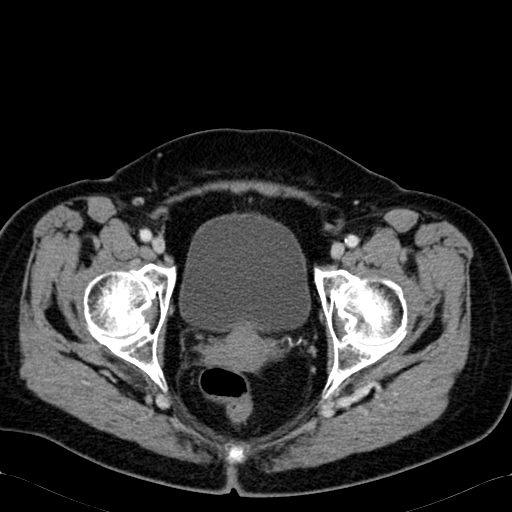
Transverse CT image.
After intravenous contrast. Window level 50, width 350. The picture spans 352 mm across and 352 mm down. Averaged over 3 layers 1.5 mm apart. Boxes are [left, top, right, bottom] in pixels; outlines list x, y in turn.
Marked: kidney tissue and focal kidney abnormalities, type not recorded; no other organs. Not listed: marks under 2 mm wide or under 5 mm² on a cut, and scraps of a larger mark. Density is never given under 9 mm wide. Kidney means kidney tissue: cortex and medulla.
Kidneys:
This slice is roughly 15 cm below the level of the kidney and shows no kidney.